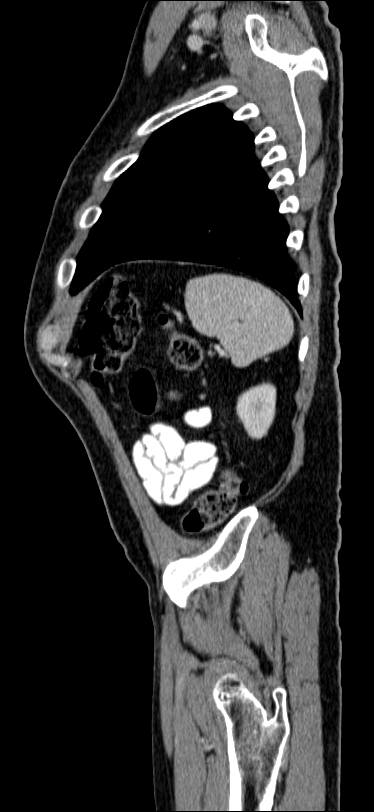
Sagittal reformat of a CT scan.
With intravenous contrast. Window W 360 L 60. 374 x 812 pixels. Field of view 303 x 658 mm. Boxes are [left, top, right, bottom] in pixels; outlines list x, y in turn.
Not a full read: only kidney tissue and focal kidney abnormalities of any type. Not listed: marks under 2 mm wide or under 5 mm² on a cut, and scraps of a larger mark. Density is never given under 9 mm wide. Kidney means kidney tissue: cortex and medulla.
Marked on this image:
The left renal parenchyma is at [236, 383, 278, 441].
No focal abnormality is marked in the left kidney on this image.